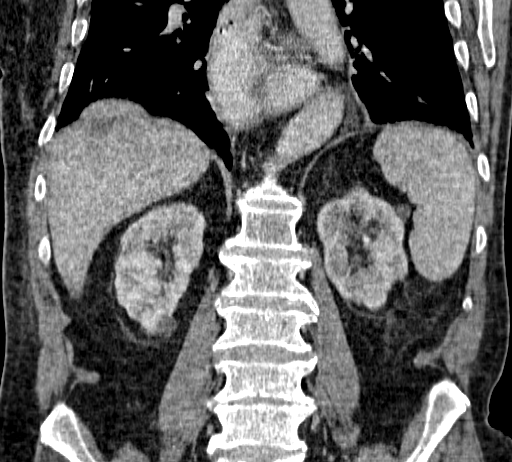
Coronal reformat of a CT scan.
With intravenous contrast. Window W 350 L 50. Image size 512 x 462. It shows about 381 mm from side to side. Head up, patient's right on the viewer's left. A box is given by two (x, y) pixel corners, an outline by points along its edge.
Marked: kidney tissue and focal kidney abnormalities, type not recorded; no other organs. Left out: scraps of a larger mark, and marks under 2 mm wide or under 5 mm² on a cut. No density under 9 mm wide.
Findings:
Right kidney tissue: outline (169, 204) (193, 204) (204, 216) (202, 256) (201, 260) (197, 265) (197, 268) (193, 270) (189, 275) (187, 290) (182, 295) (172, 318) (163, 321) (157, 326) (160, 333) (155, 331) (153, 335) (148, 335) (140, 328) (140, 326) (132, 317) (128, 316) (126, 308) (117, 302) (115, 286) (116, 260) (119, 255) (122, 236) (127, 232) (127, 230) (152, 208) (159, 208). Left kidney tissue: outline (356, 187) (362, 187) (366, 189) (372, 195) (386, 202) (390, 206) (397, 206) (396, 214) (402, 219) (407, 215) (408, 211) (410, 212) (408, 218) (404, 221) (404, 251) (408, 262) (408, 274) (403, 280) (397, 282) (390, 289) (387, 295) (386, 302) (379, 308) (369, 308) (357, 302) (353, 302) (350, 298) (340, 296) (327, 274) (325, 266) (325, 253) (317, 228) (317, 220) (319, 217) (320, 210) (326, 202) (338, 200).
| Finding | Site and notes | Size | Density | Location |
|---|---|---|---|---|
| focal abnormality, right kidney | medial lower pole | 1.5 x 1.4 cm | attenuation near 20 HU, hypodense to the adjacent parenchyma (120 HU) | (155, 317)-(178, 338) |
| focal abnormality, left kidney | lateral upper pole | 1.2 x 1.0 cm | about 20 HU inside, near water density | (395, 203)-(410, 220) |